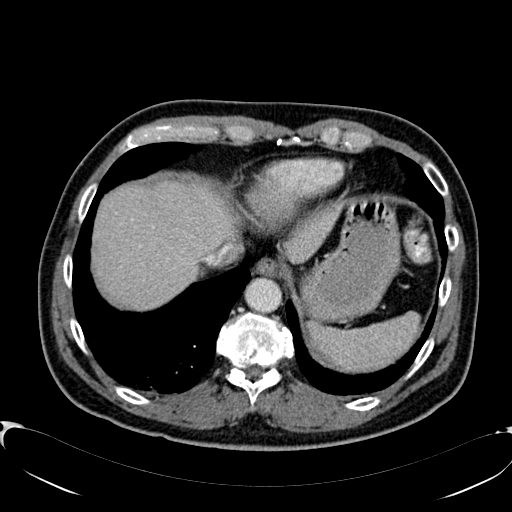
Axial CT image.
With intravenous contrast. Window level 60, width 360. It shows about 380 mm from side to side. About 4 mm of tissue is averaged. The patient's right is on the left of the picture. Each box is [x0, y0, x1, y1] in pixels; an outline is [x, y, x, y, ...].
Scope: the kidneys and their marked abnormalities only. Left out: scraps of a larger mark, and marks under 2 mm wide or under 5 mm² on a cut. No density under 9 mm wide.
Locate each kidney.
This slice is about 4 cm above the level of the kidney and shows no kidney.
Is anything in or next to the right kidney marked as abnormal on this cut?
No.
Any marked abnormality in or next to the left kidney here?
No.